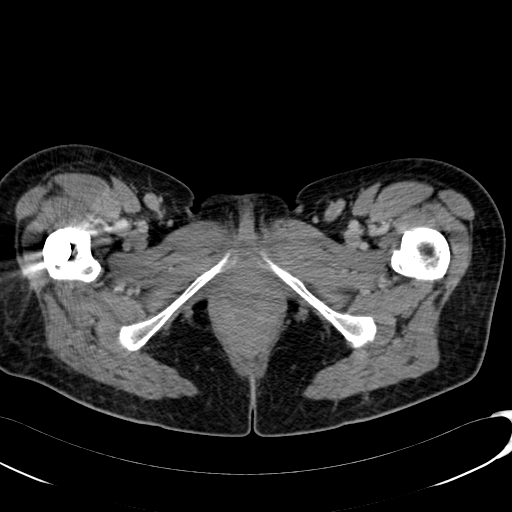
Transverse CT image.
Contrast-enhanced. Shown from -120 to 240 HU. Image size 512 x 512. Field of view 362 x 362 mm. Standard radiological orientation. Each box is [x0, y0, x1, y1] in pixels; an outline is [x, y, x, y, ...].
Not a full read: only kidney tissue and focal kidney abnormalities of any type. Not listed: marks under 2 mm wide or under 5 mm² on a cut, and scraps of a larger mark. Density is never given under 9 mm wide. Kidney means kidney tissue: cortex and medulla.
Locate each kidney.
No kidney is on this slice, which lies roughly 25 cm below the level of the kidneys.
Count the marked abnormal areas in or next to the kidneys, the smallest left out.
None.